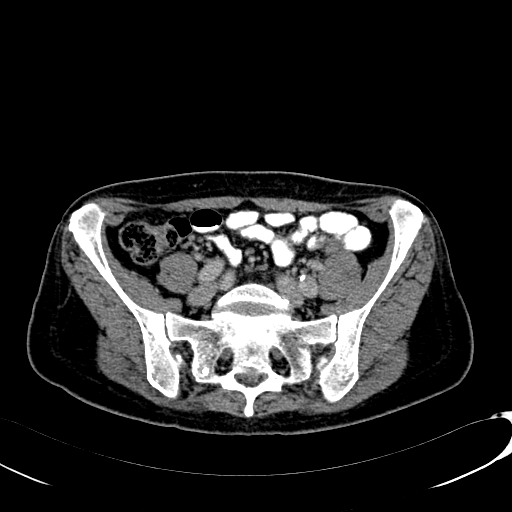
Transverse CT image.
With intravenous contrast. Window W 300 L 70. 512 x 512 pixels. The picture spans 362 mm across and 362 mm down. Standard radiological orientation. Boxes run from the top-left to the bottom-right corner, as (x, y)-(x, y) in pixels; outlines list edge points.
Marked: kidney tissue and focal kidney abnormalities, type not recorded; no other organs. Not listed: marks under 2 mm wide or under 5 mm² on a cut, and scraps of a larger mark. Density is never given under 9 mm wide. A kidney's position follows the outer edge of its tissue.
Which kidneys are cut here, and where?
This slice is roughly 9 cm below the level of the kidneys and shows no kidney.
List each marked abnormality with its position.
None.